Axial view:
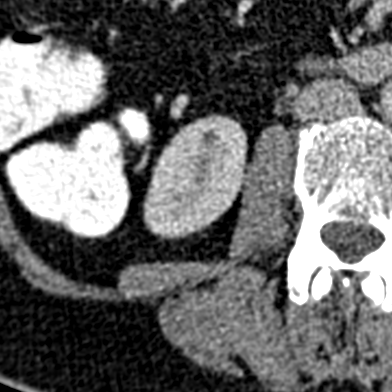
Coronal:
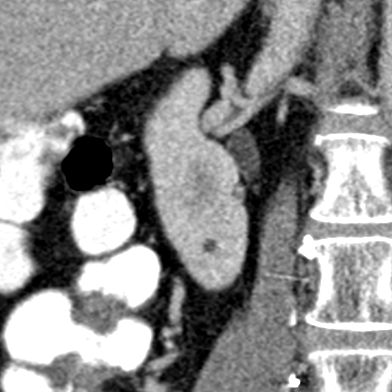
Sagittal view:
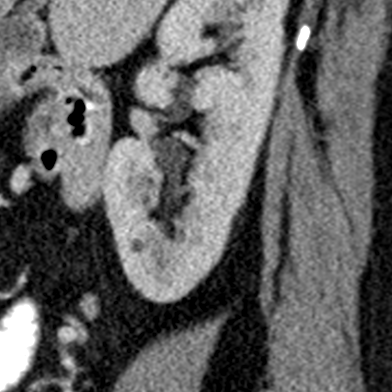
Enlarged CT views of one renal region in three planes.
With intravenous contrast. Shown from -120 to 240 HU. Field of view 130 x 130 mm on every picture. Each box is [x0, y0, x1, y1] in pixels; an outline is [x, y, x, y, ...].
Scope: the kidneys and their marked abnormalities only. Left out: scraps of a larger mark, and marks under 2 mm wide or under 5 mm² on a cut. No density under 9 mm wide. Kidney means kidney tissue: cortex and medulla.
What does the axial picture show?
Right kidney [141, 112, 251, 242]; the slice crosses its lower pole.
- Focal lesion of the right kidney, at [200, 129, 216, 146]; smaller than 5 mm in this plane.
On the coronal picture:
Right kidney [139, 65, 252, 294].
Focal lesion of the right kidney, at [201, 238, 217, 255]; under 5 mm on this cut.
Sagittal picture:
Right kidney tissue: in two parts, outline [176, 0, 289, 0, 289, 5, 285, 15, 283, 59, 276, 100, 270, 113, 268, 127, 258, 153, 252, 179, 235, 218, 223, 254, 218, 263, 192, 291, 176, 301, 156, 303, 138, 292, 122, 266, 103, 193, 105, 169, 117, 141, 129, 137, 141, 142, 151, 153, 158, 170, 158, 205, 153, 220, 161, 226, 171, 238, 177, 238, 179, 234, 175, 227, 175, 218, 187, 203, 190, 172, 197, 157, 210, 143, 203, 133, 204, 124, 209, 118, 209, 116, 198, 110, 190, 101, 197, 80, 196, 72, 238, 70, 240, 67, 234, 57, 234, 52, 241, 46, 243, 34, 242, 28, 234, 21, 224, 20, 215, 22, 204, 29, 204, 33, 207, 37, 218, 43, 216, 48, 200, 58, 192, 58, 176, 63, 162, 61, 159, 57, 156, 41, 161, 23, 167, 11] and outline [147, 66, 153, 67, 159, 76, 169, 80, 174, 84, 172, 99, 166, 107, 163, 108, 149, 107, 139, 99, 137, 91, 137, 81, 141, 71] (partly outside the picture).
- Focal lesion of the right kidney, at [129, 238, 145, 255]; under 5 mm on this cut.
The focal lesion at [200, 129, 216, 146] (axial), [201, 238, 217, 255] (coronal) and [129, 238, 145, 255] (sagittal) is one and the same: right kidney, anterior lower pole, under 5 mm on the axial cut.